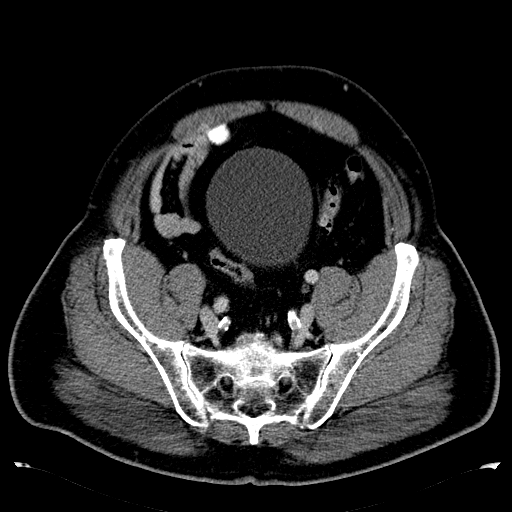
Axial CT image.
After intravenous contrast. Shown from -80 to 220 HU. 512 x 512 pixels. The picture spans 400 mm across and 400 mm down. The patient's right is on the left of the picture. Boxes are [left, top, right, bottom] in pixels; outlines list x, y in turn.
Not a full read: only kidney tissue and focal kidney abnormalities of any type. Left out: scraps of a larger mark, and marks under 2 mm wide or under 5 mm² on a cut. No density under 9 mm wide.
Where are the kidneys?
This slice is about 10 cm below the level of the kidneys and shows no kidney.
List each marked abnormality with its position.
None.